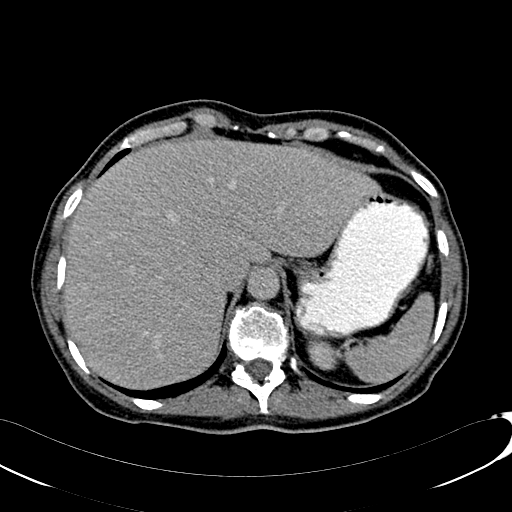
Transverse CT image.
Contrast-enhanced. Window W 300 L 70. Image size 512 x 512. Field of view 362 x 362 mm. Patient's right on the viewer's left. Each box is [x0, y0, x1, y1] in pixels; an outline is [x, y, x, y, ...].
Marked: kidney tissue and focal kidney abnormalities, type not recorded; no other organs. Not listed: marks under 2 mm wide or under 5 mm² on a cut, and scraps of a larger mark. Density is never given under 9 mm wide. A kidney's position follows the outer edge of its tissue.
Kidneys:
The right kidney is not seen on this cut. Left kidney [306, 342, 337, 373]; the slice crosses its upper pole.
No focal abnormality is marked in the left kidney on this image.